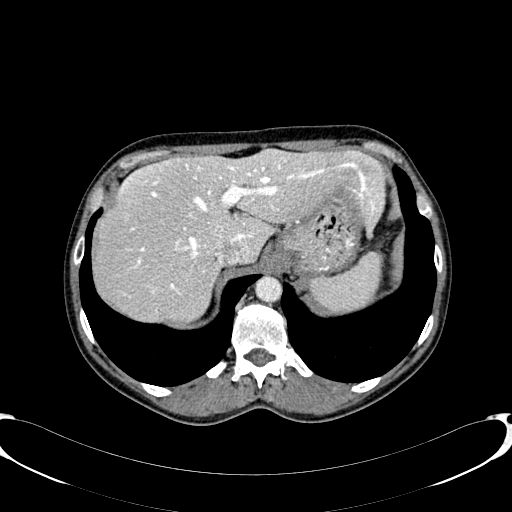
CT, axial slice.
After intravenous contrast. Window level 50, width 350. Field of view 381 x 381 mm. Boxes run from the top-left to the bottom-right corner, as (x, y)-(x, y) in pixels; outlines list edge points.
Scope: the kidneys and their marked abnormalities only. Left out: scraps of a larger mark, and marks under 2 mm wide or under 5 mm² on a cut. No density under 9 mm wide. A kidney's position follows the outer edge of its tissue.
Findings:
The slice lies above the level of the kidneys, by less than 3 cm; no kidney tissue is cut.